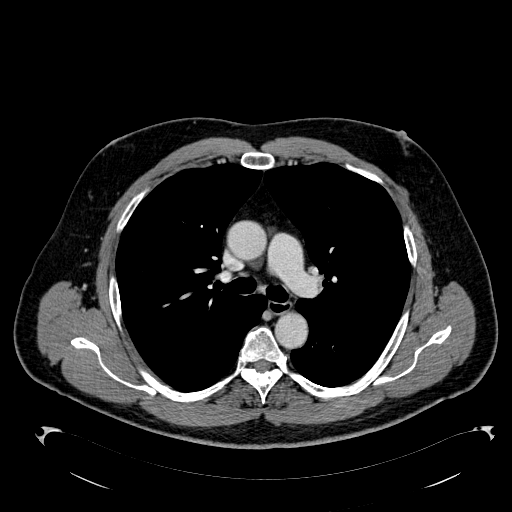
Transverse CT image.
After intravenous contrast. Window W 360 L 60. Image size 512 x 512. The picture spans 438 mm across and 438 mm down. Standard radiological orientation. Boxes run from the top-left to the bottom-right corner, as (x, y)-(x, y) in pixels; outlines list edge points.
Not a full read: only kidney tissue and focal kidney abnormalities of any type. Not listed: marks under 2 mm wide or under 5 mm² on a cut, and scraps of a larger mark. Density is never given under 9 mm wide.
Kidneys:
This slice is about 18 cm above the level of the kidneys and shows no kidney.